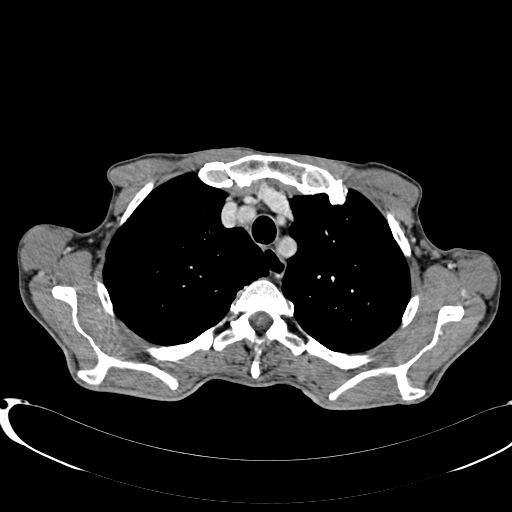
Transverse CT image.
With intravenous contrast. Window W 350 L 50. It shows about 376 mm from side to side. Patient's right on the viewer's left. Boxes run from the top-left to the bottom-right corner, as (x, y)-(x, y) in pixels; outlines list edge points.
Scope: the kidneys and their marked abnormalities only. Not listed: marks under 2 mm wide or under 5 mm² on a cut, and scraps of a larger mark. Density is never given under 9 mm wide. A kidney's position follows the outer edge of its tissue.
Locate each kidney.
The slice lies above the level of the kidneys, by about 21 cm; no kidney tissue is cut.
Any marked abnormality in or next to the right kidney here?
No.
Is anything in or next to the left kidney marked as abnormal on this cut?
No.